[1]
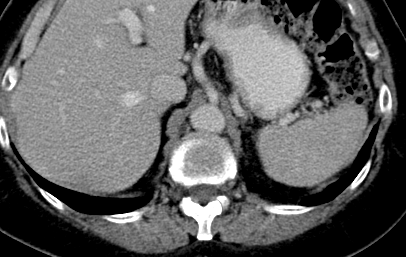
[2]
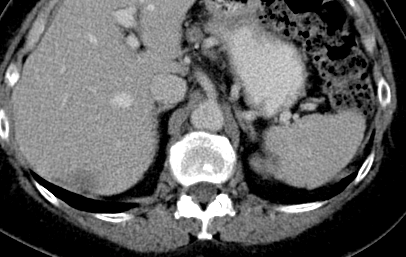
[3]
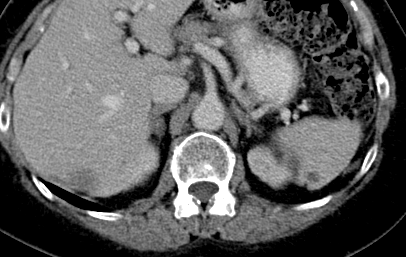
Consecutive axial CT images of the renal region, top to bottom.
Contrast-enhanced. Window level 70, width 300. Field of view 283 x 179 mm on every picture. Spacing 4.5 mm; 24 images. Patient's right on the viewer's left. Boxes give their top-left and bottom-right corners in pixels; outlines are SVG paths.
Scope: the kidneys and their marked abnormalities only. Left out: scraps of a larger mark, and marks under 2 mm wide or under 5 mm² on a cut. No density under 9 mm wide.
The left kidney comes into view on image 2. The right kidney comes into view on image 3. Image 2: left kidney x1=250 y1=153 x2=272 y2=178. No focal abnormality is marked on images 1 to 3.
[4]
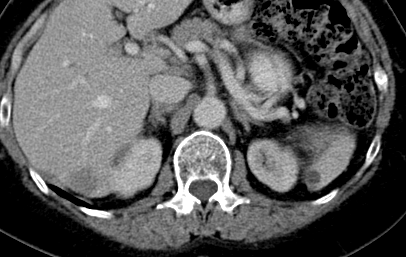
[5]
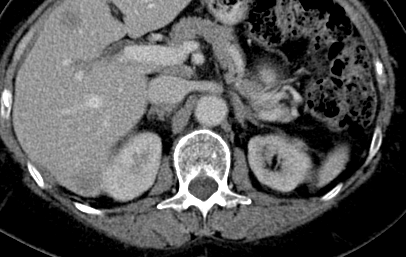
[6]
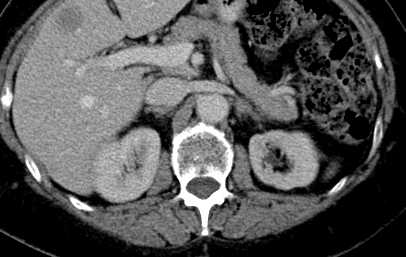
Image 6: right kidney x1=92 y1=126 x2=162 y2=204 and left kidney x1=247 y1=129 x2=320 y2=192. Images 4 to 6: no focal abnormality recorded.
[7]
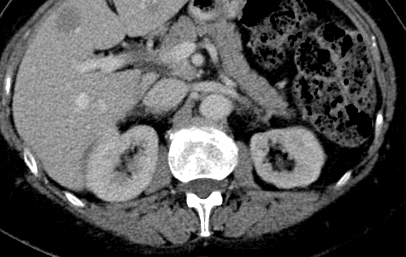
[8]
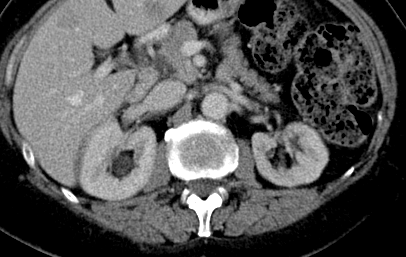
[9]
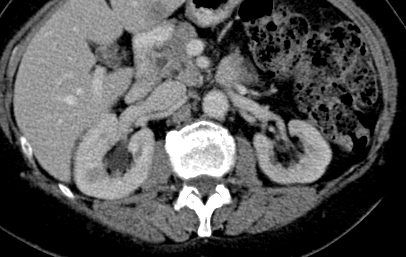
On image 7, right kidney x1=84 y1=123 x2=160 y2=203 and left kidney x1=249 y1=125 x2=327 y2=190. No focal abnormality is marked on images 7 to 9.
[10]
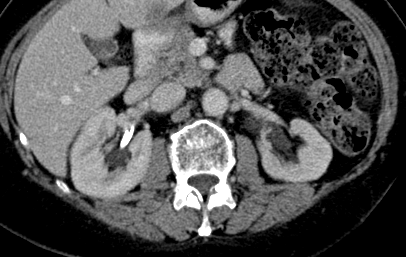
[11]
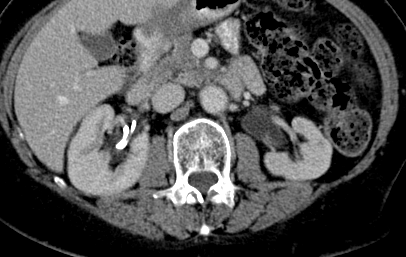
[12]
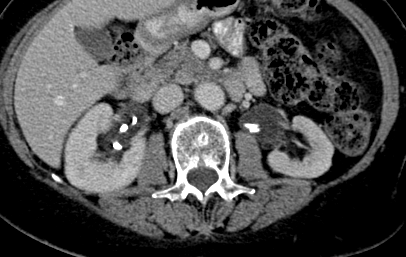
Image 12: right kidney x1=64 y1=102 x2=149 y2=195 and left kidney x1=266 y1=113 x2=336 y2=180. Images 10 to 12: no focal abnormality recorded.
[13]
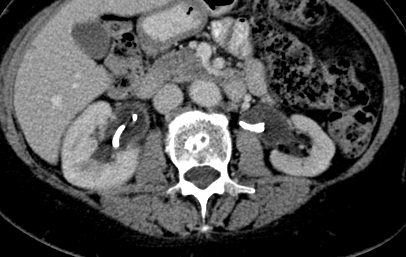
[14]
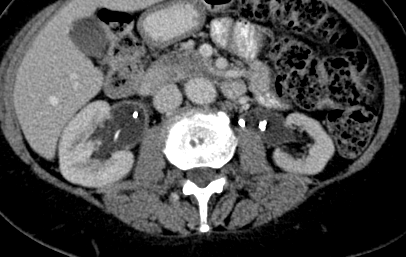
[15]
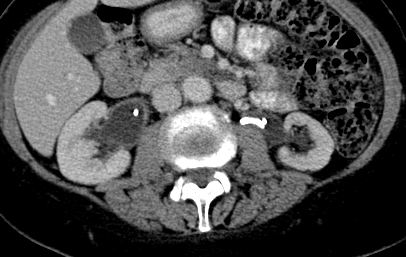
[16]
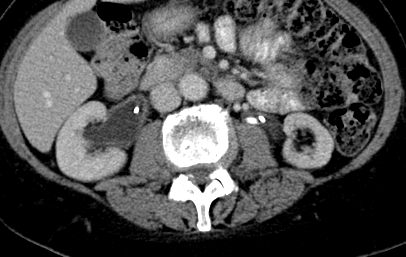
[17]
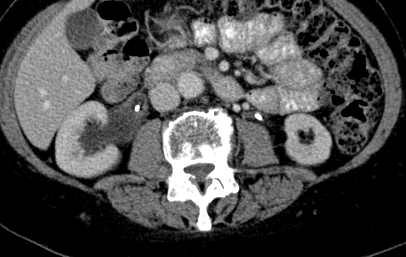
On image 16, right kidney x1=54 y1=99 x2=128 y2=183 and left kidney x1=280 y1=110 x2=336 y2=170. No focal abnormality is marked on images 13 to 17.
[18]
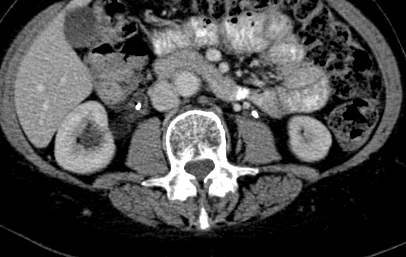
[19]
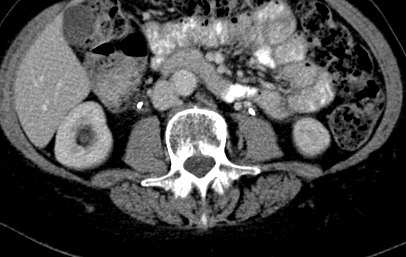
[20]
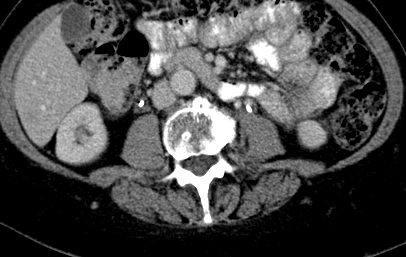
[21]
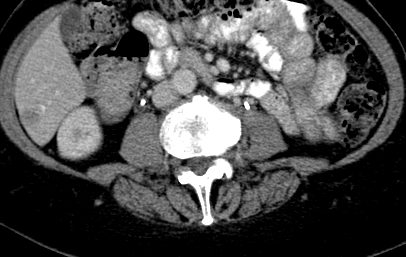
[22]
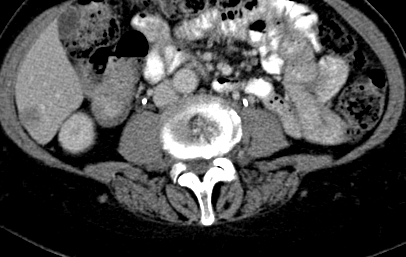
On image 20, right kidney x1=54 y1=100 x2=109 y2=166 and left kidney x1=295 y1=119 x2=329 y2=152. No focal abnormality is marked on images 18 to 22. Left kidney: last seen on image 21.
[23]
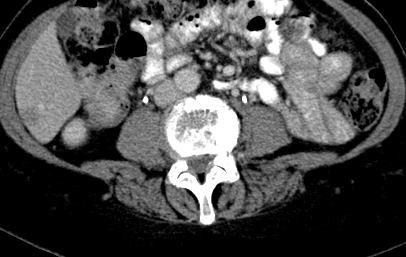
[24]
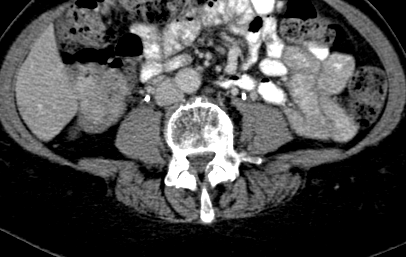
No focal abnormality is marked on images 23 to 24. Right kidney: last seen on image 23.
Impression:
The right kidney measures about 11.5 cm from pole to pole (tissue volume about 130 mL), with no marked focal abnormalities.
Left kidney: about 10 cm long, about 80 mL of kidney tissue, no marked focal abnormalities.